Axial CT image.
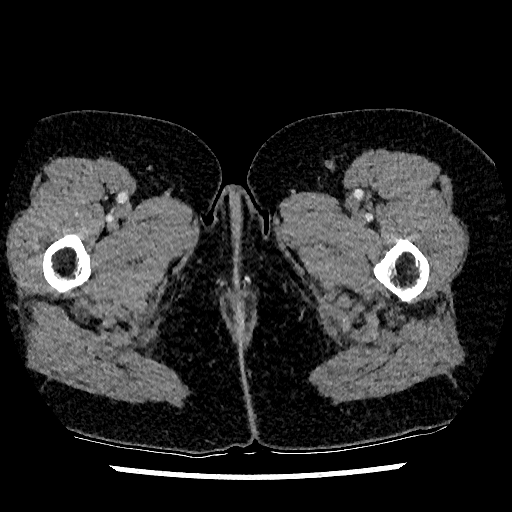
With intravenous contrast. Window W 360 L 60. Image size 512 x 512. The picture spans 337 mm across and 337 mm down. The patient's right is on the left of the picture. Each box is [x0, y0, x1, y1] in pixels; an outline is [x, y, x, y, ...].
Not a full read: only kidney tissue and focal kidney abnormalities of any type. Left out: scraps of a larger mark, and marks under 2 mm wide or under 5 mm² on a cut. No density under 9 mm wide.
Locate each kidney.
The slice lies below the level of the kidneys, by about 25 cm; no kidney tissue is cut.
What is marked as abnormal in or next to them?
None.